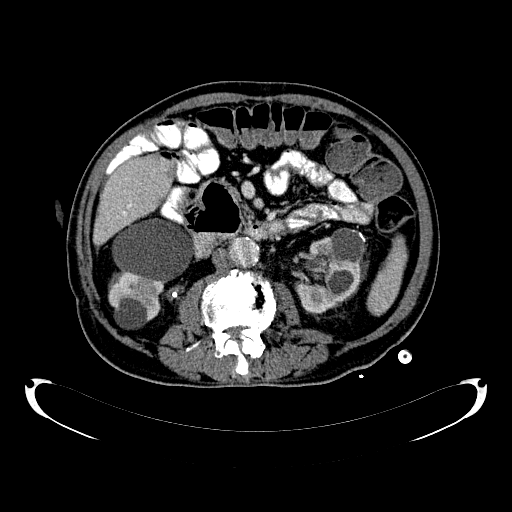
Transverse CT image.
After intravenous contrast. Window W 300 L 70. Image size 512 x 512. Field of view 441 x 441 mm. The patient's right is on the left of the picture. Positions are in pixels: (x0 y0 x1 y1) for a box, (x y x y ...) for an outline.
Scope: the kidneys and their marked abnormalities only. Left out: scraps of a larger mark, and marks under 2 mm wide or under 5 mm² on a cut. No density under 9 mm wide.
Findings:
Right kidney tissue: outline (121 271 149 279 165 281 162 286 162 292 160 294 159 311 148 321 148 312 146 307 136 299 126 297 122 298 119 302 119 307 116 310 110 305 110 302 108 300 108 291 120 281 119 272). Left kidney tissue: outline (326 237 332 237 332 248 339 262 352 263 361 259 361 284 357 293 355 292 339 305 325 312 312 314 302 307 300 298 294 289 295 283 301 281 310 286 318 286 322 288 323 288 329 283 330 289 334 293 340 294 352 283 354 279 354 277 348 271 342 269 336 271 327 281 327 274 330 269 330 267 324 262 319 265 318 260 316 258 311 258 311 245 314 242); the slice crosses its interpolar region.
- Lesion of the right kidney, 18 mm, at (107 271 121 292); attenuation near 30 HU, hypodense to the adjacent parenchyma (125 HU).
- 70 mm lesion of the right kidney, outline (151 218 160 218 178 226 184 230 192 240 192 259 186 270 180 276 174 279 167 281 158 281 140 277 119 270 113 261 112 244 118 234 135 223); average density 15 HU, near water density.
- Lesion of the right kidney, posterior part, 31 mm, at (113 296 149 331); attenuation near 10 HU, near water density, hypodense to the adjacent parenchyma (105 HU).
- Lesion of the left kidney, at (310 257 320 269); only its edge is cut here.
- 23 mm lesion of the left kidney, at (328 268 355 295); average density 5 HU, close to water in density.
- The left kidney has a lesion of 32 mm, anterolateral part, at (331 227 366 264); attenuation near 20 HU, near water density.